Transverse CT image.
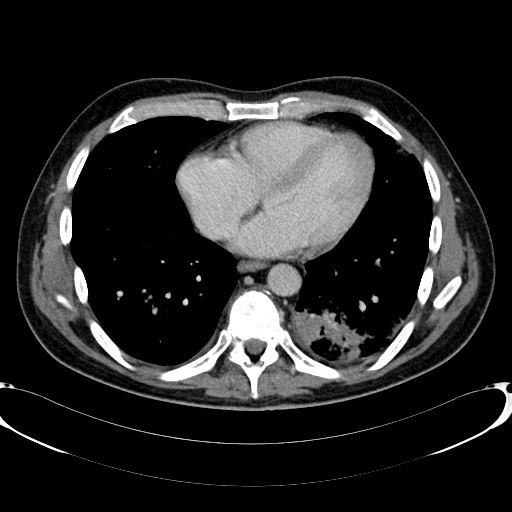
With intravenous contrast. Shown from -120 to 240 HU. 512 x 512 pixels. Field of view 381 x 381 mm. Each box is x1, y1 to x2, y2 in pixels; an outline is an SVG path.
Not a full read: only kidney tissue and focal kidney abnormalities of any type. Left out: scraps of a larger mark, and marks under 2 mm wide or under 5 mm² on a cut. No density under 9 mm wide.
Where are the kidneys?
No kidney is on this slice, which lies about 8 cm above the level of the kidneys.
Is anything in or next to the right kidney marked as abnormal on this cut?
No.
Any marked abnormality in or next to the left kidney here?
No.